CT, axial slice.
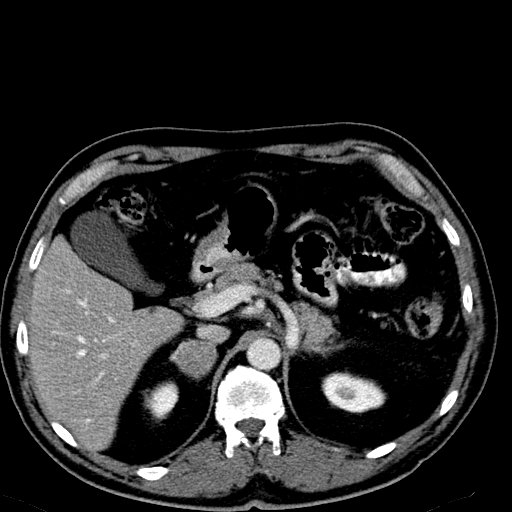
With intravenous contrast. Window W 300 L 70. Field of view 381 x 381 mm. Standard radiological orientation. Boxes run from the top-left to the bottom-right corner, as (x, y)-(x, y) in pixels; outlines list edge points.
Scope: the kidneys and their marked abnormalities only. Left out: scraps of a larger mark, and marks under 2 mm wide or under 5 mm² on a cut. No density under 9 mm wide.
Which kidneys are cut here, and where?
Right kidney (146, 382)-(179, 419), cut through its upper pole. The left renal parenchyma is at (322, 372)-(386, 415), cut through its upper pole.
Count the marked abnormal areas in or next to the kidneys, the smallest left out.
None.
No abnormality is recorded in either kidney on this cut.